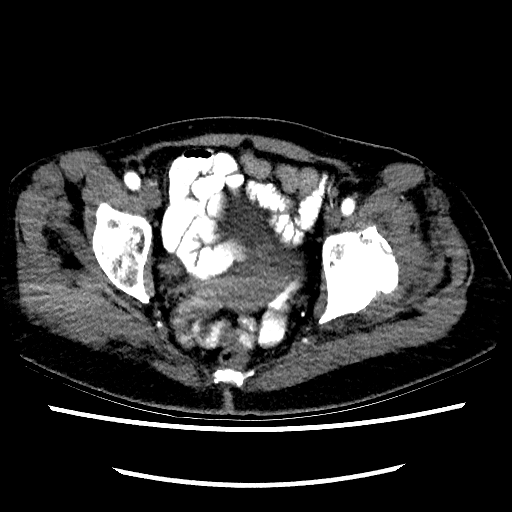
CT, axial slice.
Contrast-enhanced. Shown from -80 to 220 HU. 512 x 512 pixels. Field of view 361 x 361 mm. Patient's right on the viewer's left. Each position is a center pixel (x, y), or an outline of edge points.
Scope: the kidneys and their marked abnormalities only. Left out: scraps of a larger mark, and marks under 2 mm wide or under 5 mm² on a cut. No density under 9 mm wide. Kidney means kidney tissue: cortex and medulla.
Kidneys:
This slice is about 12 cm below the level of the kidneys and shows no kidney.